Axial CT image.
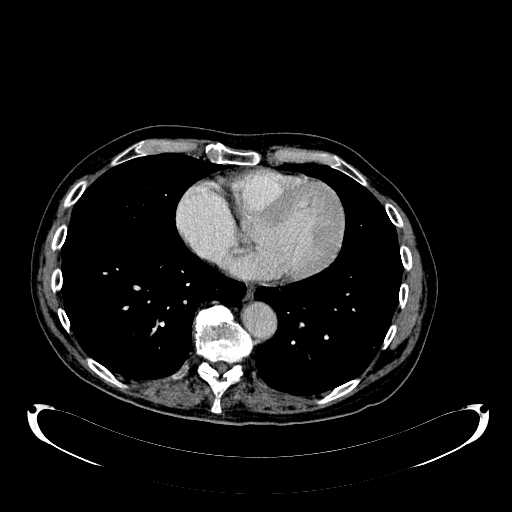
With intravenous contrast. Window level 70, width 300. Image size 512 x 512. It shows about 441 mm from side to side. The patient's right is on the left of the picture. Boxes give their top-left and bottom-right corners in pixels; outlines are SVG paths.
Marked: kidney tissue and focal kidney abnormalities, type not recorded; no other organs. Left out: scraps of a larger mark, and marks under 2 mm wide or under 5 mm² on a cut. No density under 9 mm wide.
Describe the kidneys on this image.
This slice is roughly 7 cm above the level of the kidneys and shows no kidney.